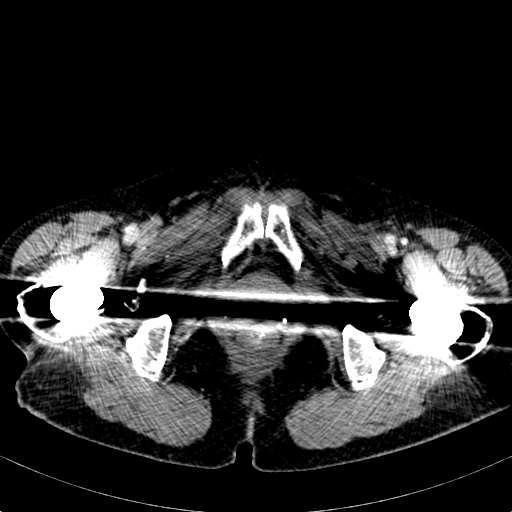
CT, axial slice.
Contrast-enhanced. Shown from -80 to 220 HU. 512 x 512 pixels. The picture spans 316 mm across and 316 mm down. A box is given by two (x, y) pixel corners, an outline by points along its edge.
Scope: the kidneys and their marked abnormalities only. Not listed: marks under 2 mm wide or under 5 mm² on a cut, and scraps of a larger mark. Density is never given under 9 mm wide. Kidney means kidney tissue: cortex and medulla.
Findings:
This slice is roughly 20 cm below the level of the kidneys and shows no kidney.